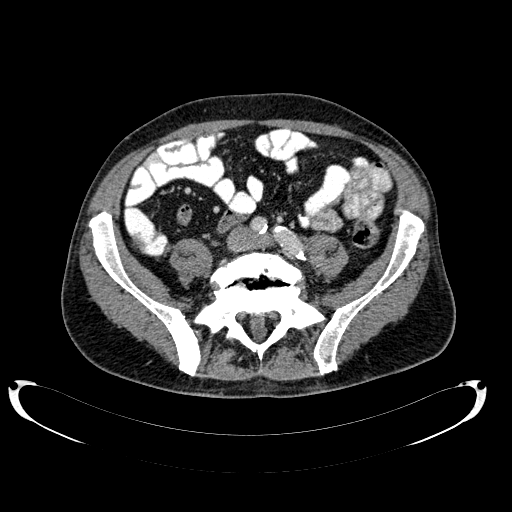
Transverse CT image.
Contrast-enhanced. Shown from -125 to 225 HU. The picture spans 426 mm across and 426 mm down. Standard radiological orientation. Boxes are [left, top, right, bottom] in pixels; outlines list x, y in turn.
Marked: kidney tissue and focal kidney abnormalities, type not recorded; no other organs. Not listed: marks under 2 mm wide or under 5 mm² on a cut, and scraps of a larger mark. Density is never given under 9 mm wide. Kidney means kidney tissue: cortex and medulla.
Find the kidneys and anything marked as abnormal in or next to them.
No kidney is on this slice, which lies roughly 5 cm below the level of the kidneys.